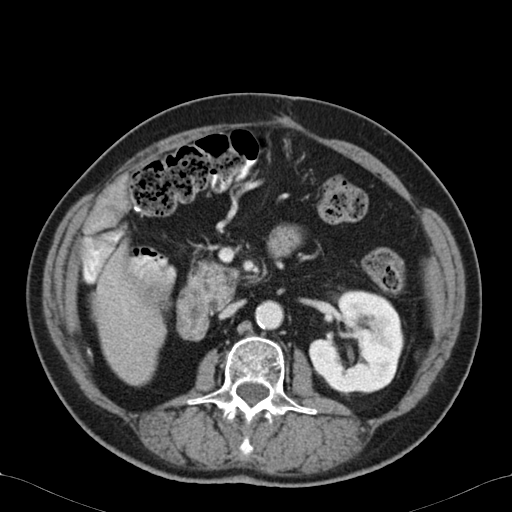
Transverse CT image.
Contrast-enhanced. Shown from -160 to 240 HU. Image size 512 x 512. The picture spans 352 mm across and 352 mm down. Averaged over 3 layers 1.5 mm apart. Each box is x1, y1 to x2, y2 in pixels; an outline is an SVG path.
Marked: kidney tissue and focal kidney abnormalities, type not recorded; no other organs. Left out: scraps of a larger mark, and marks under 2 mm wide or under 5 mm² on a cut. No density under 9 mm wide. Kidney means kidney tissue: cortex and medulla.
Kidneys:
There is no right kidney. The left renal parenchyma is at x1=308 y1=289 x2=405 y2=395, at the level of its mid portion.